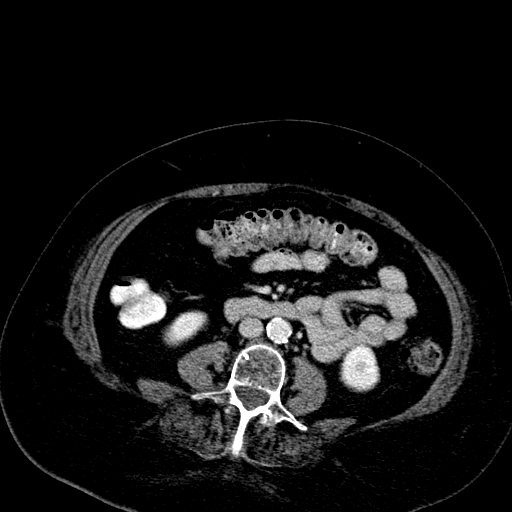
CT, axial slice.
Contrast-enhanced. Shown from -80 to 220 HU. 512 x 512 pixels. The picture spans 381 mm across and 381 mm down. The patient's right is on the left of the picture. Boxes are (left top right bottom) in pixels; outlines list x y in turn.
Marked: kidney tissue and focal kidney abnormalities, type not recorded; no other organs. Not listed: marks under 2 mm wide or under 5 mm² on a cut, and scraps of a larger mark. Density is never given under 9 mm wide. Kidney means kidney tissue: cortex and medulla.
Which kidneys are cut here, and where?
Right kidney (163 310 209 345), cut through its lower pole. Left kidney tissue: (339 343 381 392); the slice crosses its lower pole.
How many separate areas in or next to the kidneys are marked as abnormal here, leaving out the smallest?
None.
No lesion is recorded in either kidney on this cut.